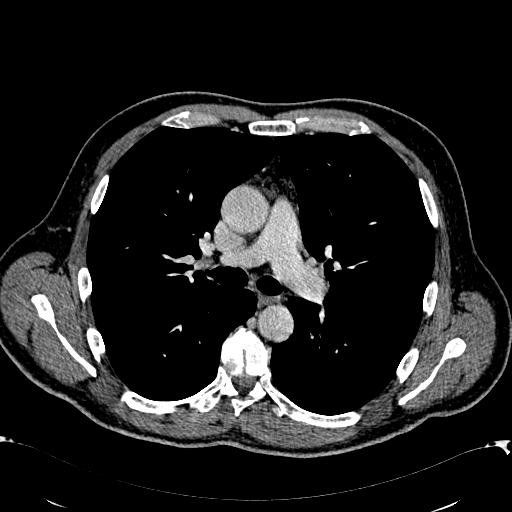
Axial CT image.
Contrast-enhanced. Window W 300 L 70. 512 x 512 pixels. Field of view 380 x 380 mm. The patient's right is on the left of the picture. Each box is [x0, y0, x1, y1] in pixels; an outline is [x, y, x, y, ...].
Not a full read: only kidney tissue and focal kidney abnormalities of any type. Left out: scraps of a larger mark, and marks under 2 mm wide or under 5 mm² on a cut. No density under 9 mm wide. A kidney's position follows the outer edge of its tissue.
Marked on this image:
This slice is about 14 cm above the level of the kidneys and shows no kidney.